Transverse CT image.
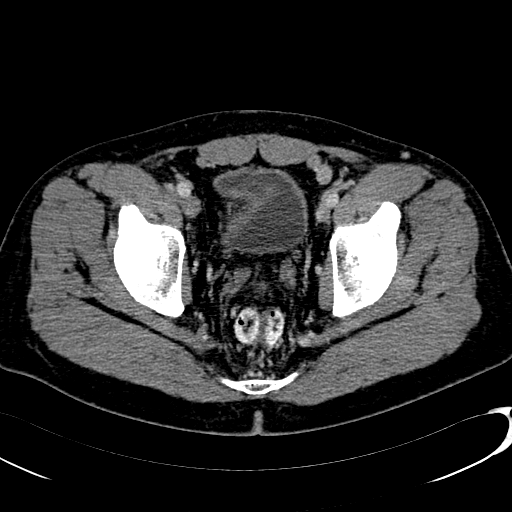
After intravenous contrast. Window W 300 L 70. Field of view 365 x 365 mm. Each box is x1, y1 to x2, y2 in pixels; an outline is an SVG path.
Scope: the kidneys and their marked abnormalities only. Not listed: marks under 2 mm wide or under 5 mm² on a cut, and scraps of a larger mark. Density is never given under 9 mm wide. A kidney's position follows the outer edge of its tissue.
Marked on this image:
This slice is about 17 cm below the level of the kidneys and shows no kidney.